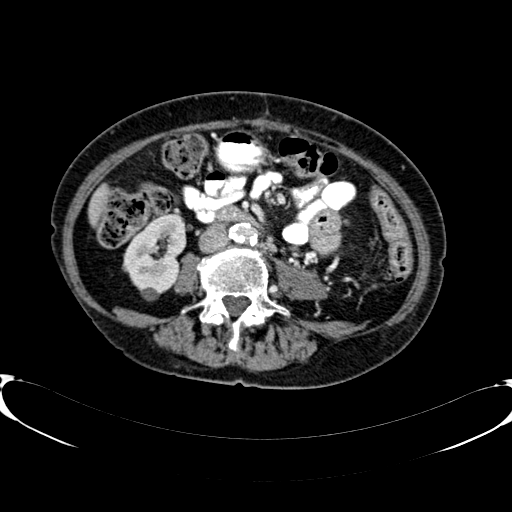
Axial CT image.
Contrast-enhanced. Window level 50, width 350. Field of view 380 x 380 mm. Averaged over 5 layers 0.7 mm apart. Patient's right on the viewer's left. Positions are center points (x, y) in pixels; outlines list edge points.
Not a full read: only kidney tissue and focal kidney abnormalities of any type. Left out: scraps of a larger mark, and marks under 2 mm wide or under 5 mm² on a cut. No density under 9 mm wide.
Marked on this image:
Right kidney tissue: outline (170, 214) (176, 214) (182, 219) (185, 224) (186, 231) (186, 248) (185, 247) (176, 256) (178, 262) (178, 275) (176, 281) (169, 289) (160, 294) (151, 287) (139, 290) (138, 287) (132, 281) (126, 267) (124, 271) (124, 254) (132, 241) (151, 222) (165, 215). The left kidney is absent.
Focal abnormality of the right kidney, posterior part, 1.5 x 1.0 cm, at center (150, 294); average density 15 HU, close to water in density.